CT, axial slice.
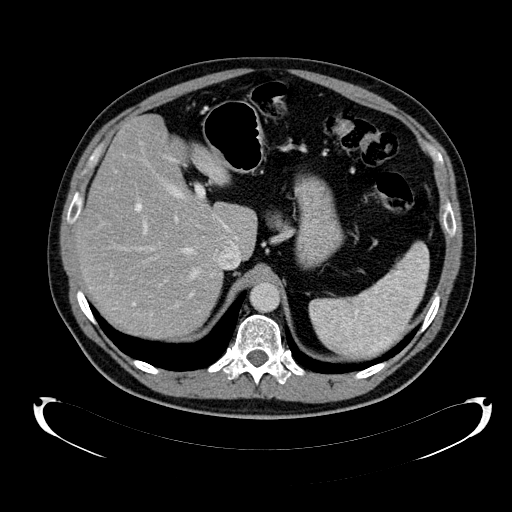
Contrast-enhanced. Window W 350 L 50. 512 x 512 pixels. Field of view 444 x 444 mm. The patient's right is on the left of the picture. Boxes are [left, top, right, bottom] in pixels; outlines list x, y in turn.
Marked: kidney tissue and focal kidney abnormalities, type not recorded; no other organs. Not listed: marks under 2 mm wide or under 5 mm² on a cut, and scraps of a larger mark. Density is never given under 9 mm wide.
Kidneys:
This slice is about 3 cm above the level of the kidneys and shows no kidney.